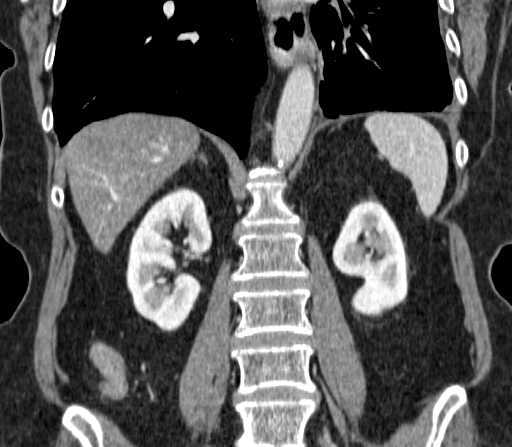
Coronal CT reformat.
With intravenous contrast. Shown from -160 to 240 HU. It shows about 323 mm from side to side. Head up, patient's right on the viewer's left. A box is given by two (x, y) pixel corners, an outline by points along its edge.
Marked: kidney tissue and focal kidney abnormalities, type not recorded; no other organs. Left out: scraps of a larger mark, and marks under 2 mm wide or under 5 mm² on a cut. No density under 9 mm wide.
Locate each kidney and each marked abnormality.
Right kidney tissue: outline (180, 190) (190, 190) (202, 198) (205, 207) (205, 215) (208, 219) (209, 227) (212, 233) (212, 242) (210, 247) (204, 252) (193, 252) (191, 247) (189, 245) (186, 245) (184, 242) (185, 238) (188, 236) (189, 232) (184, 225) (178, 221) (174, 221) (170, 228) (170, 232) (163, 237) (166, 240) (169, 240) (171, 243) (170, 260) (176, 268) (173, 271) (162, 264) (157, 268) (157, 274) (159, 276) (164, 276) (166, 278) (167, 283) (173, 283) (175, 281) (174, 279) (179, 274) (184, 276) (192, 276) (197, 282) (199, 288) (199, 294) (194, 298) (194, 302) (189, 314) (183, 323) (175, 328) (163, 328) (155, 323) (152, 319) (148, 319) (143, 316) (135, 306) (135, 301) (128, 285) (130, 250) (132, 246) (132, 240) (139, 229) (143, 219) (146, 217) (147, 213) (158, 202) (163, 200) (171, 193) (176, 193). Left kidney tissue: outline (366, 200) (377, 200) (381, 204) (394, 224) (398, 234) (402, 238) (402, 244) (405, 252) (407, 273) (406, 295) (398, 304) (394, 306) (390, 305) (388, 307) (385, 307) (381, 311) (359, 311) (356, 309) (358, 306) (355, 304) (355, 299) (359, 293) (358, 291) (364, 286) (366, 279) (363, 276) (348, 276) (342, 273) (333, 261) (333, 250) (338, 242) (340, 234) (345, 227) (351, 212) (355, 207).
No abnormality is recorded in either kidney on this cut.